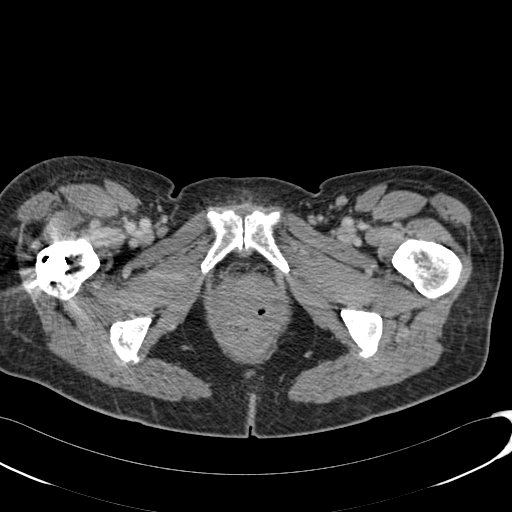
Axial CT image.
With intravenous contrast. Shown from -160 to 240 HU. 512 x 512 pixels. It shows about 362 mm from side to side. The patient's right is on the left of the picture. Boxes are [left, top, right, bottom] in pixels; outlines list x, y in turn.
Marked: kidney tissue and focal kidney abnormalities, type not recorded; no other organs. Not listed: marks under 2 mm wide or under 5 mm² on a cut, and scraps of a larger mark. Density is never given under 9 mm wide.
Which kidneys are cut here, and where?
No kidney is on this slice, which lies roughly 23 cm below the level of the kidneys.
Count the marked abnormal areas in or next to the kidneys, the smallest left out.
None.